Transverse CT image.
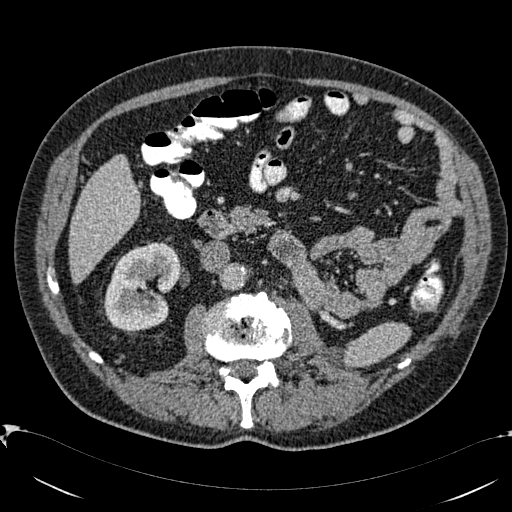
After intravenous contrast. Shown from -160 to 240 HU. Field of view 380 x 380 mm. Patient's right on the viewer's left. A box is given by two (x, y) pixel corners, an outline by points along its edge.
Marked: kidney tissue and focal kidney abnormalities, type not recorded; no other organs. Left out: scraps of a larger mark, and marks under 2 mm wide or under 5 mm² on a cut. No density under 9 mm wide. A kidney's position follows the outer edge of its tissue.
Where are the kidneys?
Right kidney (103, 241)-(183, 333). The left kidney is absent.
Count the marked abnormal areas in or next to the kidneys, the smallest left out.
None.
No abnormality is recorded in the right kidney on this cut.